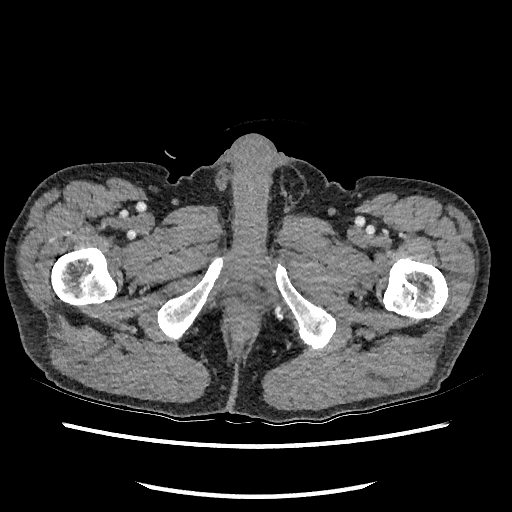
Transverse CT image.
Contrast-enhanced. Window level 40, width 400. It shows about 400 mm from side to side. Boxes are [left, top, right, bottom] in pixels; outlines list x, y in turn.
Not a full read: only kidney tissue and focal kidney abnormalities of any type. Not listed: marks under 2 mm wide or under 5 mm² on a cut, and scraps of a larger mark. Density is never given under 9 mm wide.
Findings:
The slice lies below the level of the kidneys, by about 24 cm; no kidney tissue is cut.